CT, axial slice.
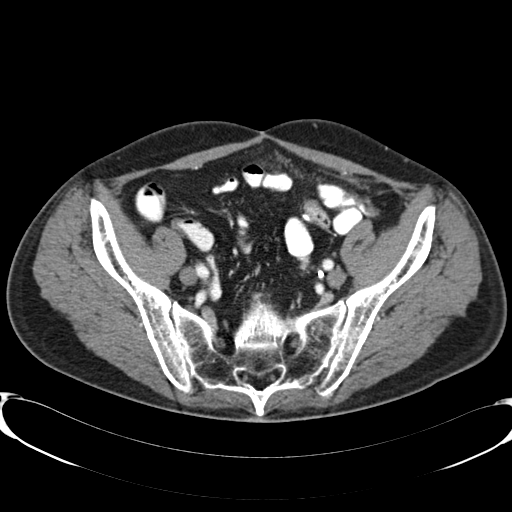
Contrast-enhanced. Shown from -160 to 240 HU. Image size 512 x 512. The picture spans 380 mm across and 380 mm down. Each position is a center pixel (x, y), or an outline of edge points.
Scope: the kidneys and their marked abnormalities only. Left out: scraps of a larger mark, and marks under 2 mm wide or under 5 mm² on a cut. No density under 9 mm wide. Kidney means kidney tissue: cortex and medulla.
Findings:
The slice lies below the level of the kidneys, by about 12 cm; no kidney tissue is cut.